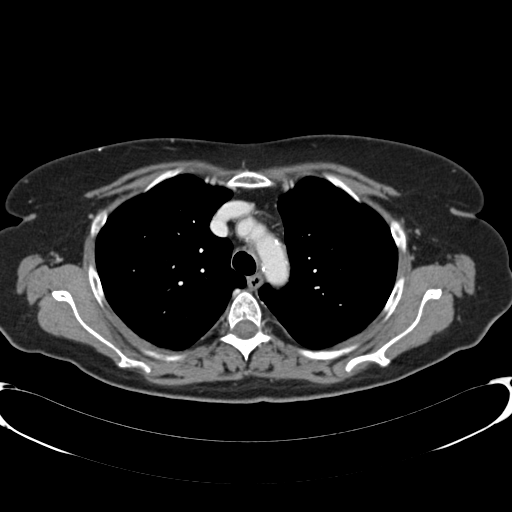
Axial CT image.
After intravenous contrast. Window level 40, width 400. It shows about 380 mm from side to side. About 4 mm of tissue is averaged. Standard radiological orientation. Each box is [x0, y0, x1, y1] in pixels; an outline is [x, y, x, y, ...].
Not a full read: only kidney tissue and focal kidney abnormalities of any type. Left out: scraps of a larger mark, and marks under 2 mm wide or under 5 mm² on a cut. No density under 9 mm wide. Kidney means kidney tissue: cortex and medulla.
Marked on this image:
No kidney is on this slice, which lies about 21 cm above the level of the kidney.